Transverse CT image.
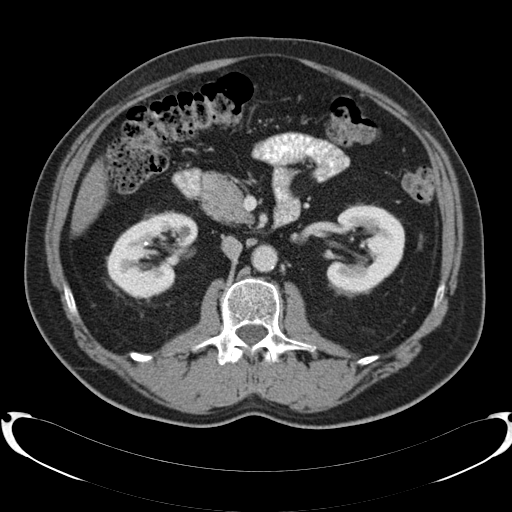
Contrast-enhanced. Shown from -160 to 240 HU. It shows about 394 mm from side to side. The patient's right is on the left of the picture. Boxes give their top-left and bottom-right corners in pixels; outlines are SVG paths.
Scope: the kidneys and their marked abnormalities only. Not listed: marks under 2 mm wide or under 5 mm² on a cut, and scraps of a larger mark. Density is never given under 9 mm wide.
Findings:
Right kidney tissue: outline M160 213H180L188 215L195 221L198 228V233L194 243L189 247H184L180 239V235L187 237L191 233V229L188 225L182 226L179 232L170 230L163 232L147 246V247L152 251V254L143 258L137 264V265L144 270H148L158 265L169 256L175 255L178 257V264L173 267L175 279L173 285L162 292L147 298H134L121 289L110 277L108 273V259L115 242L133 225L140 221H145L152 218Z. Left kidney x1=326 y1=204 x2=407 y2=293, at the level of its mid portion.
- Focal lesion of the right kidney, anteromedial part, 10 mm, at x1=178 y1=224 x2=192 y2=238; attenuation near 35 HU, darker than the nearby kidney tissue (about 150 HU).
The left kidney shows no marked focal lesion here.